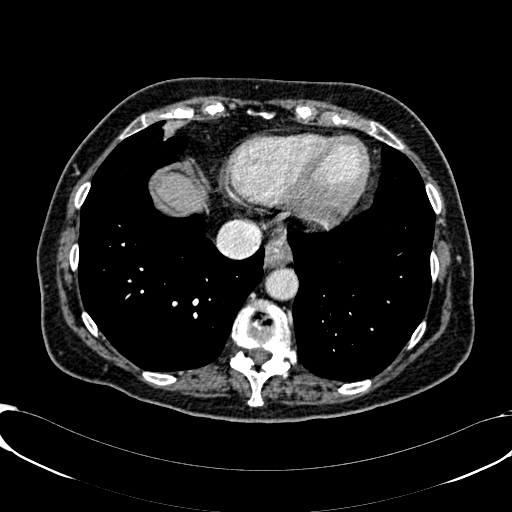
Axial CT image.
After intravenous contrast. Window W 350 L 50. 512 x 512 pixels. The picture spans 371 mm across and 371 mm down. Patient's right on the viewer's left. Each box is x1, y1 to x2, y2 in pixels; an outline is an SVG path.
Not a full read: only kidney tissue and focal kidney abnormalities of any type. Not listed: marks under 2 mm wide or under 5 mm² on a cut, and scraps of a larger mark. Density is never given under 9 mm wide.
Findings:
No kidney is on this slice, which lies roughly 3 cm above the level of the kidneys.